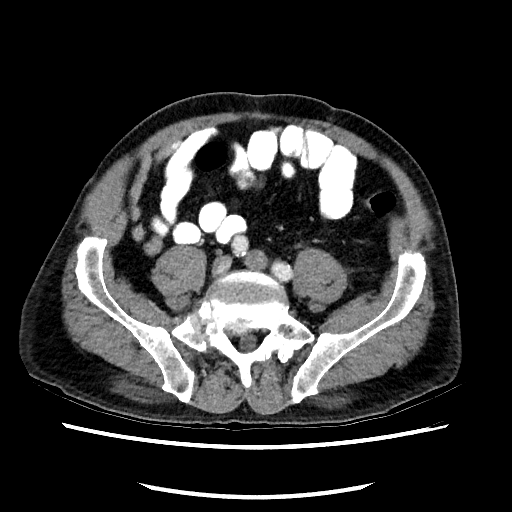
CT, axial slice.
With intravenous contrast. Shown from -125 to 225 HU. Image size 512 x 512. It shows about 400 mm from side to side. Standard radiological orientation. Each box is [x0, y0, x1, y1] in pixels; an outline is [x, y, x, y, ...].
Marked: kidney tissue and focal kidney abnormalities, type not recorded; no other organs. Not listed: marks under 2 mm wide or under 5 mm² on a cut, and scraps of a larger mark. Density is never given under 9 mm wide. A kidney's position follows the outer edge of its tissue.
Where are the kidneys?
This slice is roughly 7 cm below the level of the kidneys and shows no kidney.
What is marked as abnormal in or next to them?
None.